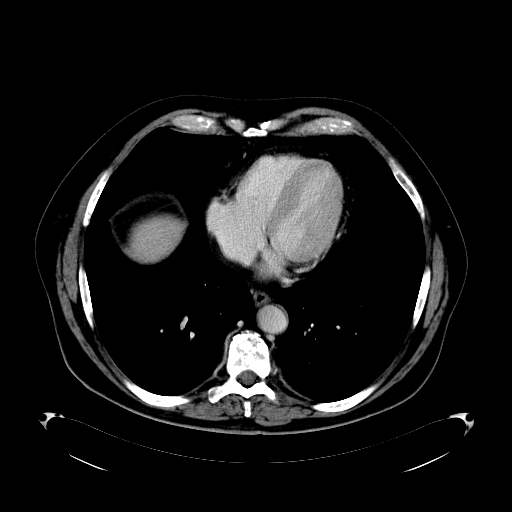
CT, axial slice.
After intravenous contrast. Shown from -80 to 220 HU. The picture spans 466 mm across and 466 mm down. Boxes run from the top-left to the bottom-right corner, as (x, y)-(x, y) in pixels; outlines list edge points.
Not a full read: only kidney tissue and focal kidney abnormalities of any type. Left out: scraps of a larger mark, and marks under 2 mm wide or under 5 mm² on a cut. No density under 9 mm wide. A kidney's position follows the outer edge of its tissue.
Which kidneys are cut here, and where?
No kidney is on this slice, which lies roughly 12 cm above the level of the kidneys.
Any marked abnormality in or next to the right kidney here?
No.
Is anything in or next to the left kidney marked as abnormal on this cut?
No.